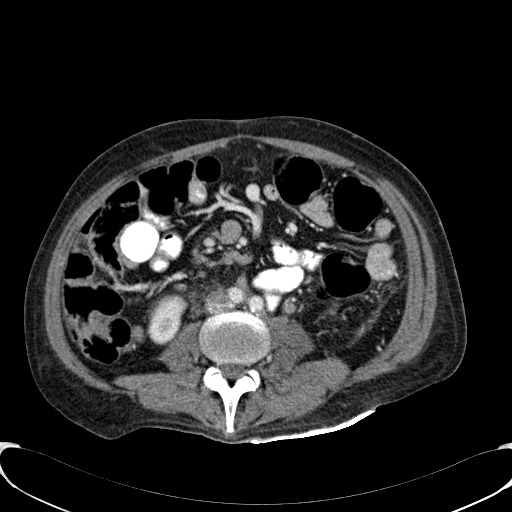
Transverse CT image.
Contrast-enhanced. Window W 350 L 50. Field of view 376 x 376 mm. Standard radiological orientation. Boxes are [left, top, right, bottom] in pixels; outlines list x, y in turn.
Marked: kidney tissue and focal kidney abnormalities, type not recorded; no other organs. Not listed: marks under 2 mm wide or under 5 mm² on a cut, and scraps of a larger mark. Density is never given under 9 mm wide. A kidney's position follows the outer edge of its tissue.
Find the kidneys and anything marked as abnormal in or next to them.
Right kidney tissue: [148, 296, 188, 345], cut through its lower third. This cut lies at the very end of the left kidney.
The right kidney shows no marked abnormality here.